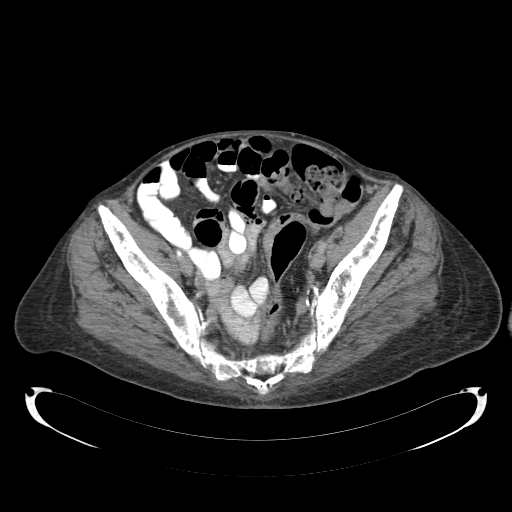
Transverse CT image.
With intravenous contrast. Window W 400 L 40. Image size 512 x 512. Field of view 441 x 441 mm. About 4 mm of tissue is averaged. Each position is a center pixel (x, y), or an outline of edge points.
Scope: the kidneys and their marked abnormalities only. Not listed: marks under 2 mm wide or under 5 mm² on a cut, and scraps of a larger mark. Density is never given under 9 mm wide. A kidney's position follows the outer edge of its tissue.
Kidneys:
No kidney is on this slice, which lies roughly 6 cm below the level of the kidneys.